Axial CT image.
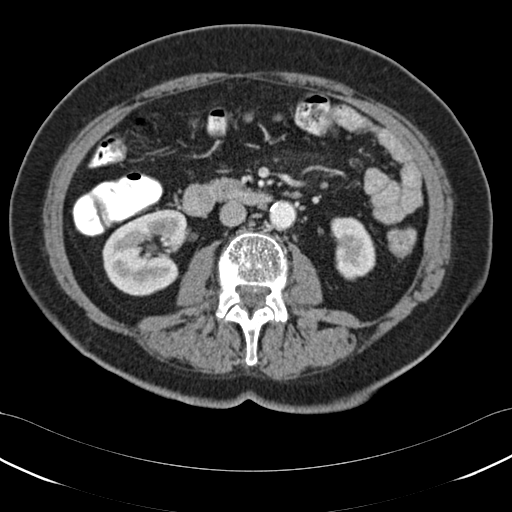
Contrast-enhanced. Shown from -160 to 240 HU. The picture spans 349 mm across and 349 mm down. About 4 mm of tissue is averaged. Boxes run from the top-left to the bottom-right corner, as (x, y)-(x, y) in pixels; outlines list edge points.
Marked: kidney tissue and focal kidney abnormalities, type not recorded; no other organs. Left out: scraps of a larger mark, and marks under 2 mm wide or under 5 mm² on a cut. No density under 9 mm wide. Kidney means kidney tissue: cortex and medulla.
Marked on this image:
The right renal parenchyma is at (101, 208)-(189, 297). Left kidney (330, 215)-(378, 282).
Right renal abnormality, at (114, 259)-(123, 268); only its edge is cut here.